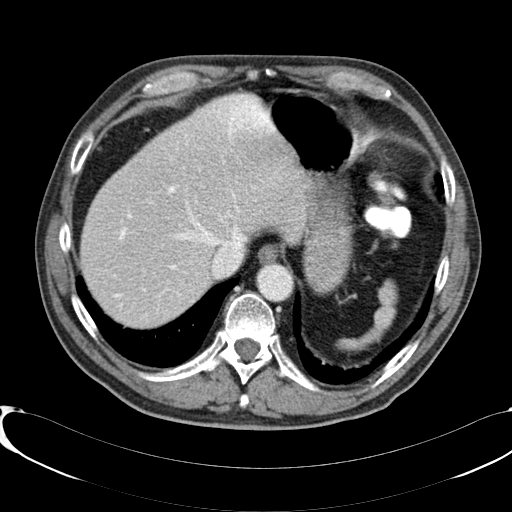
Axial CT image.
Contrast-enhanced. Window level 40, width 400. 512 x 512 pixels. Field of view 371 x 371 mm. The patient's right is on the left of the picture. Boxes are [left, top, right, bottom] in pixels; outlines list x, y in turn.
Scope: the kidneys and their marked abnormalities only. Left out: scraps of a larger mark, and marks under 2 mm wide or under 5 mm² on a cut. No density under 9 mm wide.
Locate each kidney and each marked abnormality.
No kidney is on this slice, which lies about 5 cm above the level of the kidneys.